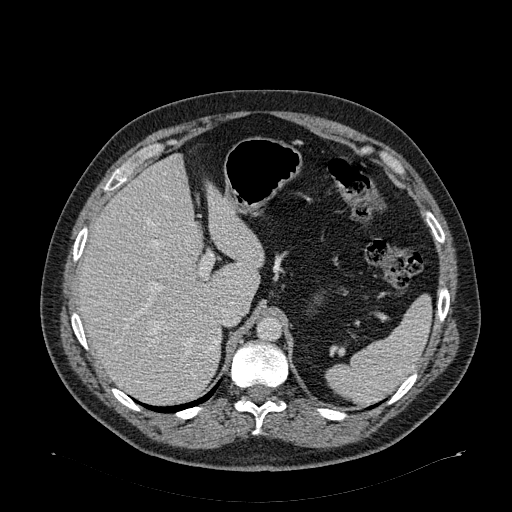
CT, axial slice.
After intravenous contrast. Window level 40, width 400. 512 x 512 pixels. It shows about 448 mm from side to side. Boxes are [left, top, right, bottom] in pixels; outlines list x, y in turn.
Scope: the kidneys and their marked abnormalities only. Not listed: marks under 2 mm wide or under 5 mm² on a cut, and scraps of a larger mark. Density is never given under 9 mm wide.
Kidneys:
This slice is less than 3 cm above the level of the kidneys and shows no kidney.